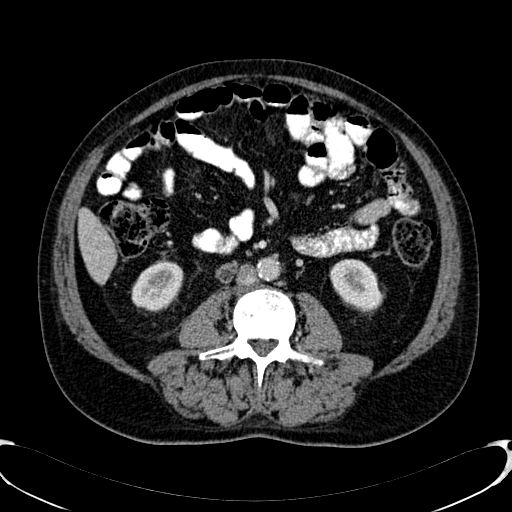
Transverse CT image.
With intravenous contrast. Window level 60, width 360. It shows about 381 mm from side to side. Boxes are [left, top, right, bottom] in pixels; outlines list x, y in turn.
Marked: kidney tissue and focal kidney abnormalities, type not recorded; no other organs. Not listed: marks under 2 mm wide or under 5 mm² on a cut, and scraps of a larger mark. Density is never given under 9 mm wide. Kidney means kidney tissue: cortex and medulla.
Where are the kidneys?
The right renal parenchyma is at [130, 260, 186, 314], cut through its lower pole. Left kidney tissue: [329, 257, 385, 314], at the level of its lower pole.
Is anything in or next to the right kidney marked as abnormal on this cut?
No. No focal abnormality is marked in the right kidney on this image.
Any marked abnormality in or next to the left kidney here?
No. The left kidney shows no marked focal lesion here.